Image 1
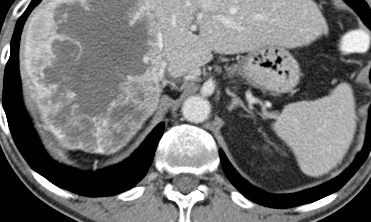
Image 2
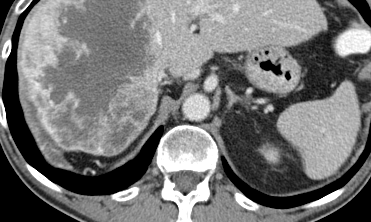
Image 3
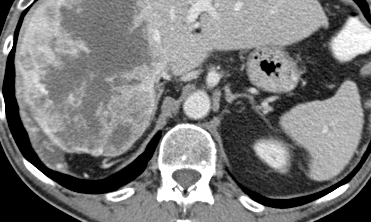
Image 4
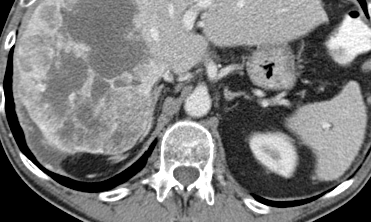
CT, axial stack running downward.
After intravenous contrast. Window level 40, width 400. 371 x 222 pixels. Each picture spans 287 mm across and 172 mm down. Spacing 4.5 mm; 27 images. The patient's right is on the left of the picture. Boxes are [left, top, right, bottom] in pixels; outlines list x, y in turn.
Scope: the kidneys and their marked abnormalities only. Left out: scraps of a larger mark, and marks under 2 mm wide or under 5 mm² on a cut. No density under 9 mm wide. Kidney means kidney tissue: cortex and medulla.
The left kidney comes into view on image 2. Image 3: left kidney [252, 137, 290, 174]. Images 1 to 4: no lesion recorded.
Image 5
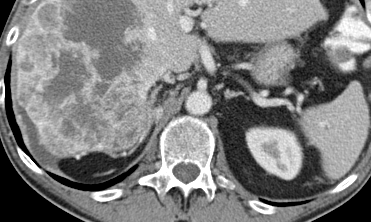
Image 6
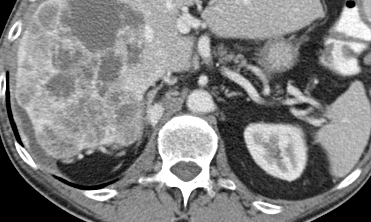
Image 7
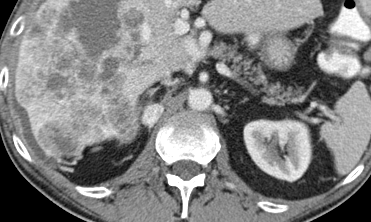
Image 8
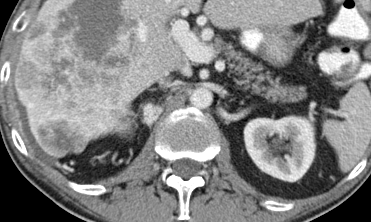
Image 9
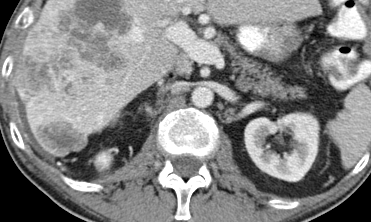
On image 5, left kidney [244, 125, 305, 182]. Images 5 to 9: no lesion recorded.
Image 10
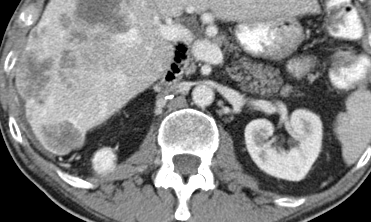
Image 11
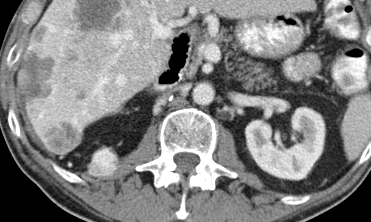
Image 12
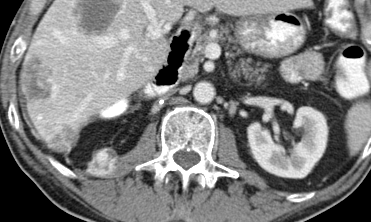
On image 11, left kidney [244, 106, 327, 182]. No lesion is marked on images 10 to 12.
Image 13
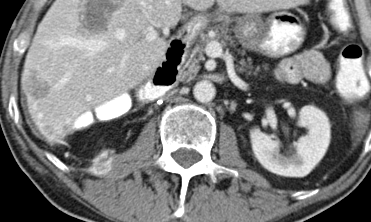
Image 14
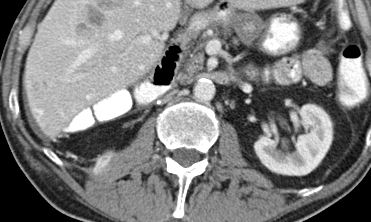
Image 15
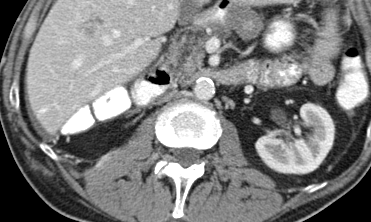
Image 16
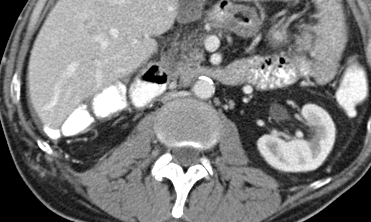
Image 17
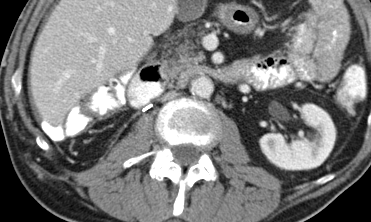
Image 14: left kidney [252, 102, 334, 177]. Images 13 to 17: no lesion recorded.
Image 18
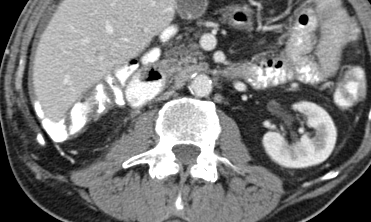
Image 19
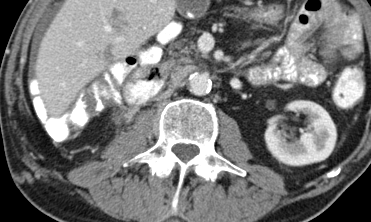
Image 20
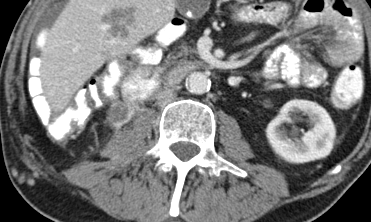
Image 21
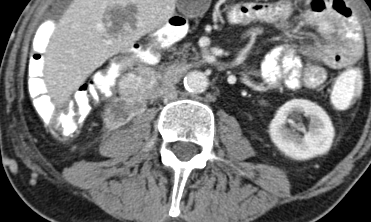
On image 18, left kidney [261, 99, 339, 170]. Images 18 to 21: no lesion recorded.
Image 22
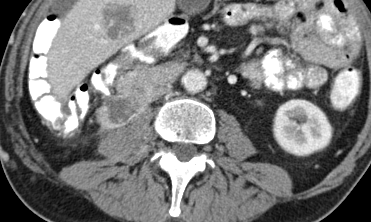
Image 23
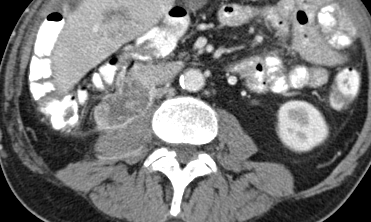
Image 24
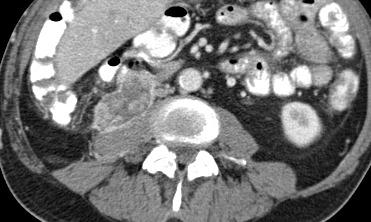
On image 24, left kidney [280, 99, 323, 147]. Images 22 to 24: no lesion recorded.
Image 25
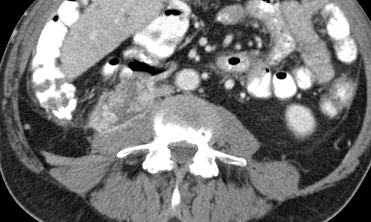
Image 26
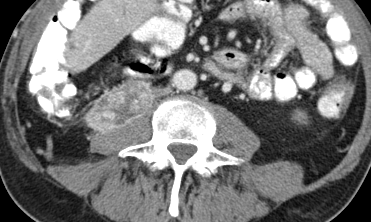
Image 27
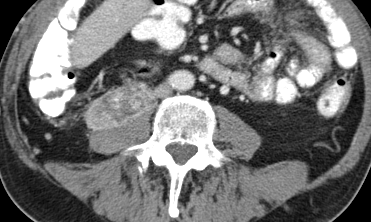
On image 26, left kidney [292, 108, 309, 125]. Images 25 to 27: no lesion recorded. The left kidney ends on image 26.
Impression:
There is no right kidney.
Left kidney: about 12 cm long, about 160 mL of kidney tissue, no marked lesions.